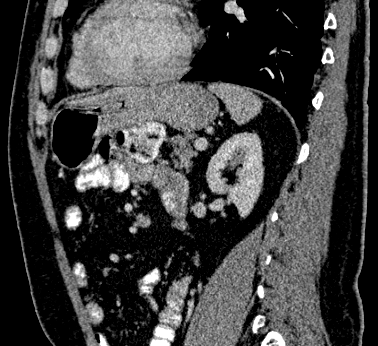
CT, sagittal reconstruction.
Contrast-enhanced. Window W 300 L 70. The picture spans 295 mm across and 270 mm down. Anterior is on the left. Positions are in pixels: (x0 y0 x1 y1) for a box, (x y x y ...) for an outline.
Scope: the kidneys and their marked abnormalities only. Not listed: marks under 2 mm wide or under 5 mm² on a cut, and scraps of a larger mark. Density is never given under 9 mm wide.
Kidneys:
Left kidney (205 130 266 220).
The left kidney shows no marked focal abnormality here.